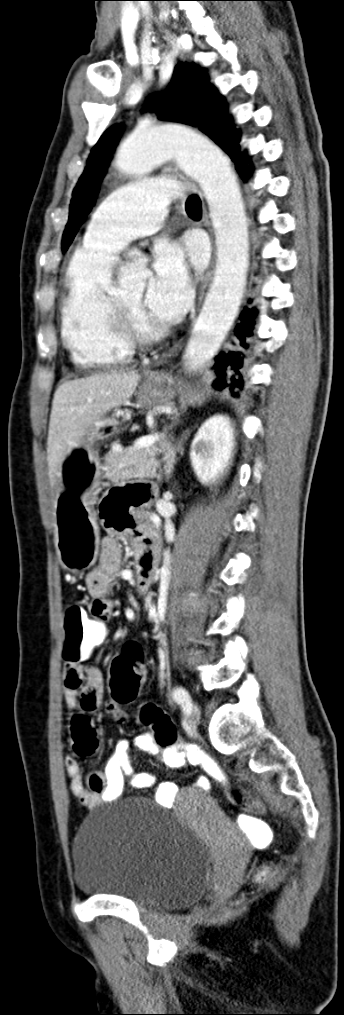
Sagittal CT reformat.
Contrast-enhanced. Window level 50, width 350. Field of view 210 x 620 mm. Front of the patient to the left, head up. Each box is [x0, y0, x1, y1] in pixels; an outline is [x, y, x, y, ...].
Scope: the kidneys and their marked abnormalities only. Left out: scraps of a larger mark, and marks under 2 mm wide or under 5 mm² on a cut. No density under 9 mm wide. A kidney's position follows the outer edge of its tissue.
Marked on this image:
Left kidney tissue: outline [213, 416, 226, 416, 232, 421, 233, 432, 235, 435, 235, 449, 233, 452, 232, 463, 224, 480, 218, 488, 214, 491, 210, 491, 198, 480, 193, 471, 190, 460, 190, 452, 192, 449, 196, 452, 199, 453, 208, 447, 201, 442, 200, 442, 192, 448, 191, 444, 201, 426, 209, 418].
Abnormality of the left kidney, anterior part, 1.0 x 0.7 cm, at [191, 440, 210, 454].